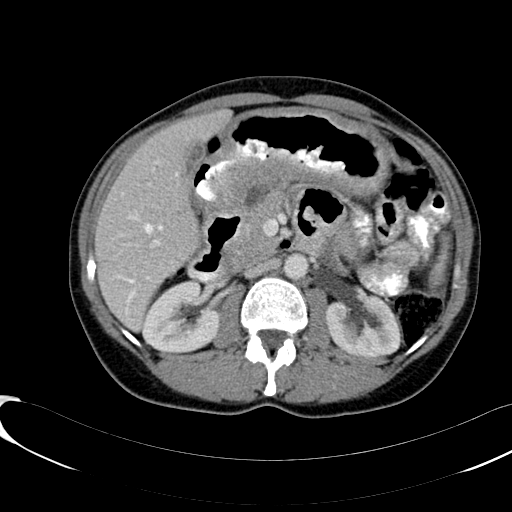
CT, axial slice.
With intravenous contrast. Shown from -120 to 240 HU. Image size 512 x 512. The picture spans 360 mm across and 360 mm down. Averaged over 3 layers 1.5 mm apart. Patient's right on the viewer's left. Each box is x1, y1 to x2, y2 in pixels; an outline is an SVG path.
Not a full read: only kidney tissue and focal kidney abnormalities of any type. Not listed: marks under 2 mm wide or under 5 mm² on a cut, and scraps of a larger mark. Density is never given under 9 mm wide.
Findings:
The right renal parenchyma is at x1=140 y1=280 x2=220 y2=354; the slice crosses its middle third. Left kidney tissue: x1=324 y1=294 x2=402 y2=360; the slice crosses its middle third.
The left kidney shows no marked abnormality here.